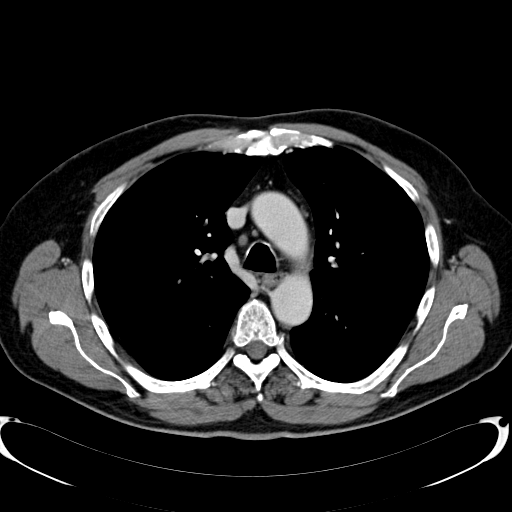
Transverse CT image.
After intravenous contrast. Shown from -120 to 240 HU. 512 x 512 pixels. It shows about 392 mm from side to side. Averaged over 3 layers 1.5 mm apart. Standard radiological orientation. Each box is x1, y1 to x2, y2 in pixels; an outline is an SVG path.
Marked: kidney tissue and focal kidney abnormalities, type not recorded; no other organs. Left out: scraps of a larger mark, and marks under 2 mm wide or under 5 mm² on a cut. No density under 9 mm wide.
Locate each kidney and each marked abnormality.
This slice is about 18 cm above the level of the kidneys and shows no kidney.